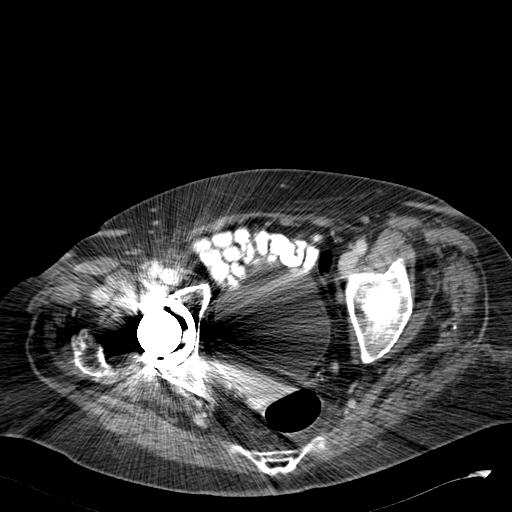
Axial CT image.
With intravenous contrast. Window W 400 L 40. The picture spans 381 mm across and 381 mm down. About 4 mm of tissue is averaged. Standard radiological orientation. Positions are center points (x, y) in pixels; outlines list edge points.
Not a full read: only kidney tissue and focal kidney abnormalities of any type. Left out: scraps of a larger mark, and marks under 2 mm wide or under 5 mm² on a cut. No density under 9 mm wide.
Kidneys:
No kidney is on this slice, which lies about 12 cm below the level of the kidneys.